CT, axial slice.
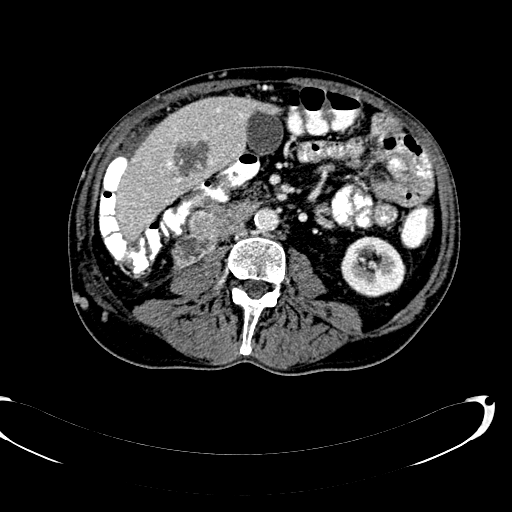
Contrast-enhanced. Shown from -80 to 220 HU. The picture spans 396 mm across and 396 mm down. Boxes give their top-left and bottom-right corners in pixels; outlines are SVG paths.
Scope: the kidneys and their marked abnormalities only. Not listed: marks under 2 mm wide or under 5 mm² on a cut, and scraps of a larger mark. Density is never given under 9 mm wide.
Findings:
There is no right kidney. Left kidney tissue: x1=339 y1=235 x2=407 y2=298, cut through its lower third.
The left kidney shows no marked focal abnormality here.